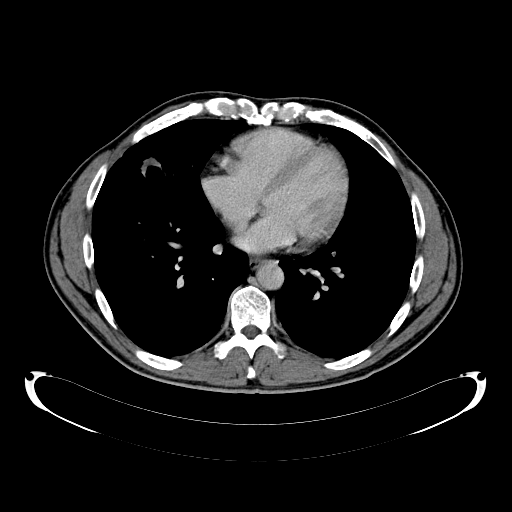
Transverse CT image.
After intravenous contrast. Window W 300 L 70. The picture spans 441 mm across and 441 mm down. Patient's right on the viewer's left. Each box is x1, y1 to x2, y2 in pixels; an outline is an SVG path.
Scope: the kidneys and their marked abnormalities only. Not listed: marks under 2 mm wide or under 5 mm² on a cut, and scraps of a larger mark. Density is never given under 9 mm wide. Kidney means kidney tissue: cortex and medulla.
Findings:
The slice lies above the level of the kidneys, by roughly 11 cm; no kidney tissue is cut.